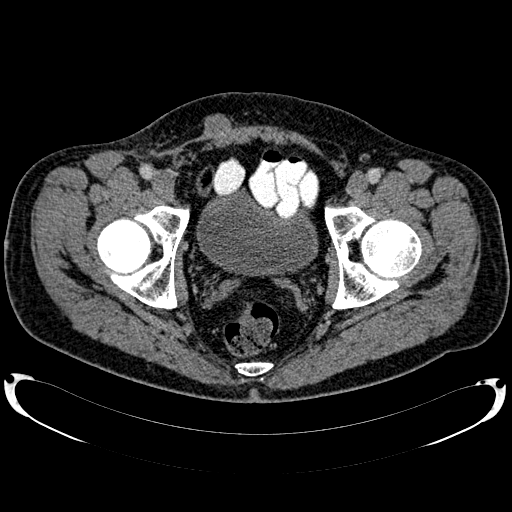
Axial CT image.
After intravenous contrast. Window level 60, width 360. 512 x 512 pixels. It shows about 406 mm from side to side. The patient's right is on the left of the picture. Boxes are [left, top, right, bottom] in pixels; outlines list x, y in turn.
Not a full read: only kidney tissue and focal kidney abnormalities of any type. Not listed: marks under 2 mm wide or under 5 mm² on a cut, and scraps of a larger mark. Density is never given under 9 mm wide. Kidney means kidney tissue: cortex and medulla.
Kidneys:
The slice lies below the level of the kidneys, by roughly 17 cm; no kidney tissue is cut.